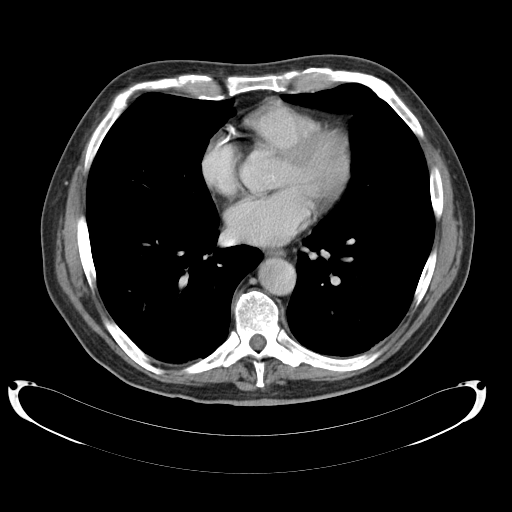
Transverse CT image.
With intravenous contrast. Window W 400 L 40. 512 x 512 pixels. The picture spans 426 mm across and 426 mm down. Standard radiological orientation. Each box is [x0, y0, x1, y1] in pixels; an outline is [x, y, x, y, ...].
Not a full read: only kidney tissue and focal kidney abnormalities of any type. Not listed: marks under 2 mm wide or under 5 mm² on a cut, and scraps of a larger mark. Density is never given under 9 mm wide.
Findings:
This slice is about 9 cm above the level of the kidneys and shows no kidney.